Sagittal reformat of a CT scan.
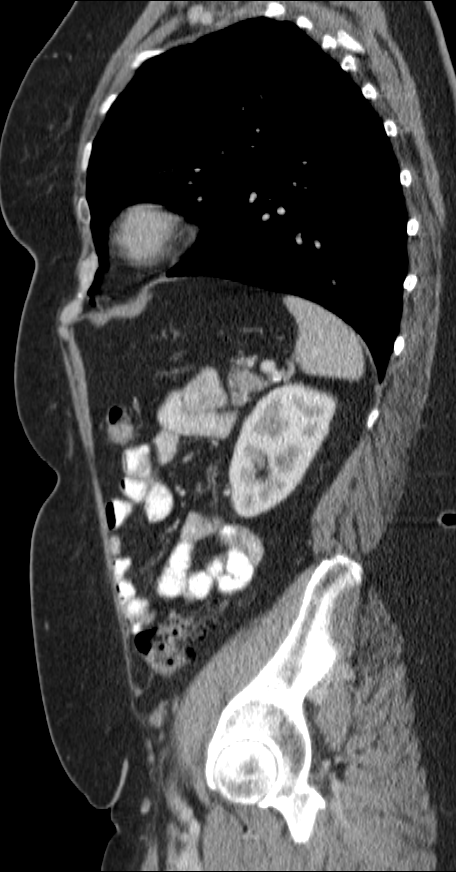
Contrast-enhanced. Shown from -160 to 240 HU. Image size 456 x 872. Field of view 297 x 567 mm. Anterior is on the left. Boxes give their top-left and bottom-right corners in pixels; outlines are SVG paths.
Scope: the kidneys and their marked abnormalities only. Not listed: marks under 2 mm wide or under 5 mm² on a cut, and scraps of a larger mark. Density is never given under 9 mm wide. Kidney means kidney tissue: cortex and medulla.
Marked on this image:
The left renal parenchyma is at x1=227 y1=382 x2=338 y2=521.
No focal abnormality is marked in the left kidney on this image.